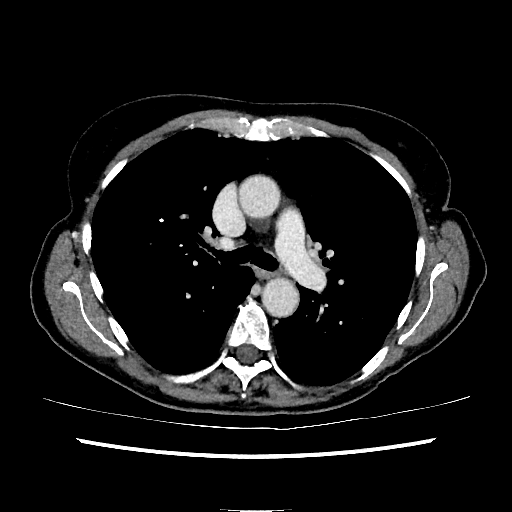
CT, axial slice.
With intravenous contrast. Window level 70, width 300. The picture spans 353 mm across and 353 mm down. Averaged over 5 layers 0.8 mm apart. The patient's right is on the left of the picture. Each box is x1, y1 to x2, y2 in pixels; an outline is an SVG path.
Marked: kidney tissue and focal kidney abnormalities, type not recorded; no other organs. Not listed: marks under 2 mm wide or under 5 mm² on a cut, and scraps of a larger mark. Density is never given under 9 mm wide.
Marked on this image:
The slice lies above the level of the kidneys, by roughly 16 cm; no kidney tissue is cut.